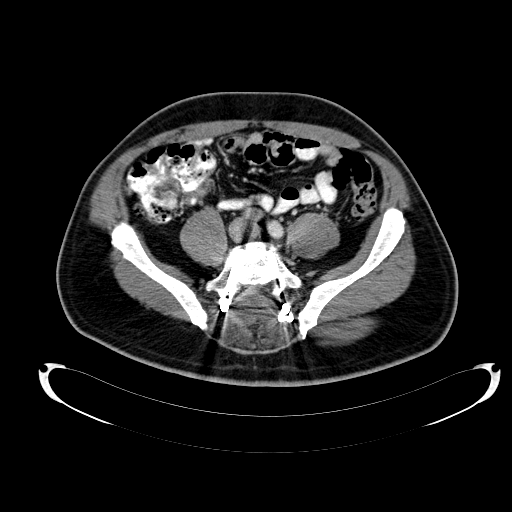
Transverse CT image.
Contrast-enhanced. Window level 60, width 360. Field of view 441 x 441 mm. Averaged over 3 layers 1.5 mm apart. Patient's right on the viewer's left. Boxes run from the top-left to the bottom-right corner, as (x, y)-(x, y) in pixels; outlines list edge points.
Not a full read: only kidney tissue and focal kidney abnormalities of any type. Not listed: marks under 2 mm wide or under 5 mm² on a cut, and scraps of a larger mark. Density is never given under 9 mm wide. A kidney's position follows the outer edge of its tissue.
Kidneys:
The slice lies below the level of the kidneys, by about 5 cm; no kidney tissue is cut.